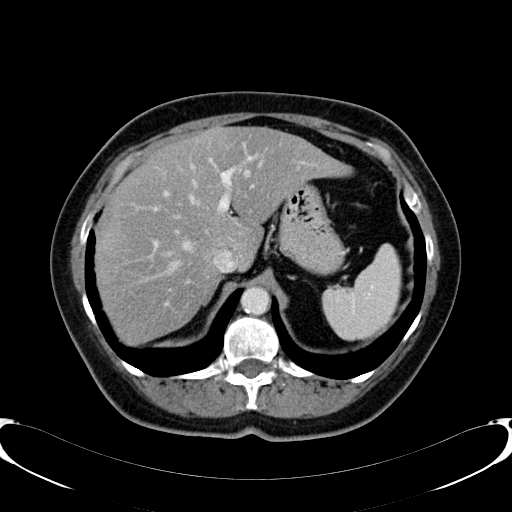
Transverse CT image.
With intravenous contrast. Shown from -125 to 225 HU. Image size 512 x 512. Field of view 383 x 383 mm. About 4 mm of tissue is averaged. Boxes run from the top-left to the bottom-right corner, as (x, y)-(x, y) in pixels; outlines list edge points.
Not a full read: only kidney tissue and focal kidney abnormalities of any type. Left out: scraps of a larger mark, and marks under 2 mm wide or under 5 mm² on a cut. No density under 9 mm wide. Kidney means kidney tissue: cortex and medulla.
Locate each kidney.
No kidney is on this slice, which lies less than 3 cm above the level of the kidneys.
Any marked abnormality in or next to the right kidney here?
No.
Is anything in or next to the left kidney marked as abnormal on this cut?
No.